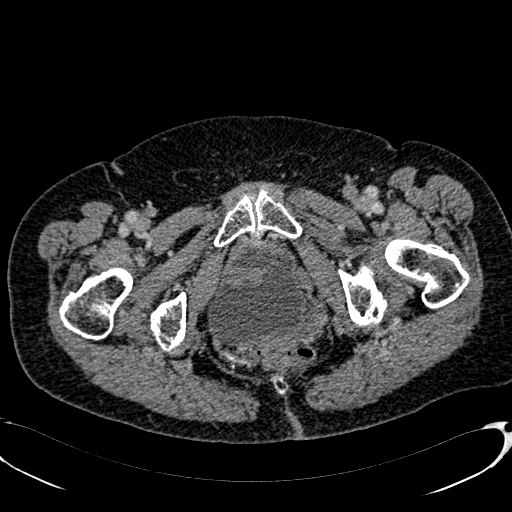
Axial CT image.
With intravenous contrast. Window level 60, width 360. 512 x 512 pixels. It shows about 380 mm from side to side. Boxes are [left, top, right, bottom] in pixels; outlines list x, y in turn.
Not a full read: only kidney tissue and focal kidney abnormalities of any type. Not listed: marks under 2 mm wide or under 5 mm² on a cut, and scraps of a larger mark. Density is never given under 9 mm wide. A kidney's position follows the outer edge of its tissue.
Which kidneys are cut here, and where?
No kidney is on this slice, which lies about 15 cm below the level of the kidneys.
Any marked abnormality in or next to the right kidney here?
No.
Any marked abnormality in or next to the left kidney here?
No.